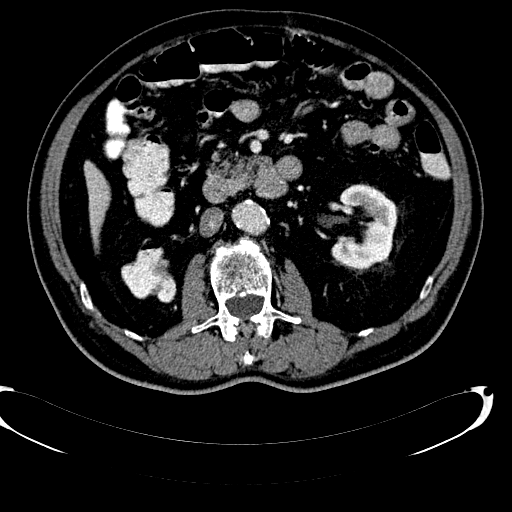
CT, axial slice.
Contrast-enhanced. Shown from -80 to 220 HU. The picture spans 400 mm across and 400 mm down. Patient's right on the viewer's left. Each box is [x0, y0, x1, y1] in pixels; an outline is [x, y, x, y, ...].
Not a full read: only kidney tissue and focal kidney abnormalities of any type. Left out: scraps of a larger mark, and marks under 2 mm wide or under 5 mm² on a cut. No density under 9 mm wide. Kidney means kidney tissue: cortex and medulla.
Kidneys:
There is no right kidney. Left kidney tissue: outline [354, 184, 364, 184, 365, 186, 378, 189, 396, 205, 397, 211, 396, 228, 394, 229, 393, 233, 392, 251, 390, 252, 387, 259, 381, 262, 377, 262, 370, 268, 366, 269, 349, 268, 348, 266, 342, 264, 341, 262, 335, 259, 332, 252, 334, 244, 340, 238, 346, 238, 349, 241, 353, 241, 356, 243, 363, 243, 366, 229, 369, 227, 371, 221, 374, 219, 370, 213, 364, 207, 346, 205, 343, 204, 340, 200, 340, 195, 347, 188, 356, 185], at the level of its interpolar region.